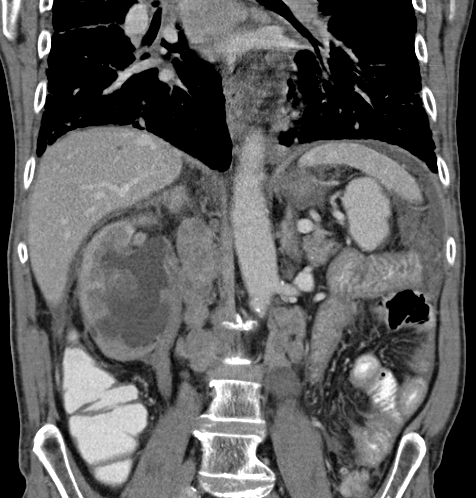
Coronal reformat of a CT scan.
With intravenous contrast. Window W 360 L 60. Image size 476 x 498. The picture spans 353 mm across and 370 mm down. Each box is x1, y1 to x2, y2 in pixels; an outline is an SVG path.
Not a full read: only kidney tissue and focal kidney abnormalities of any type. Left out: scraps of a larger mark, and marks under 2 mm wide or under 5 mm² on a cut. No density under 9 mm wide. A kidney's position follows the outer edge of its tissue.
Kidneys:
Right kidney tissue: in three parts, outline M119 218H130L134 221H141L142 225L138 226L134 230L128 250L124 257L116 265L103 268H92L89 271L88 276L92 280L105 283L109 288L106 292L113 296L110 299H106L102 302L106 306L107 311L98 321L96 325L103 334L121 341L133 348H136L151 343L157 344L151 350L147 358L136 360H116L107 357L102 352L95 341L97 335L96 333L93 331L90 332L85 326V319L83 316L82 306L78 294V271L84 247L99 229Z, x1=164 y1=270 x2=190 y2=287 and x1=169 y1=298 x2=185 y2=313. The left kidney is not seen on this cut.
39 mm lesion of the right kidney, outline M91 268L119 269L125 273L134 276L140 283L139 290L132 300L118 302L116 301L118 293L115 289H111L104 283L89 279L88 277L89 270Z; average density 35 HU. 6 mm lesion of the right kidney, at x1=90 y1=329 x2=98 y2=338. The right kidney has a lesion of 11 mm, at x1=160 y1=290 x2=177 y2=298. 10 mm lesion of the right kidney, at x1=165 y1=264 x2=181 y2=276.
Summary: four separate marked areas, the largest 39 mm on the right.